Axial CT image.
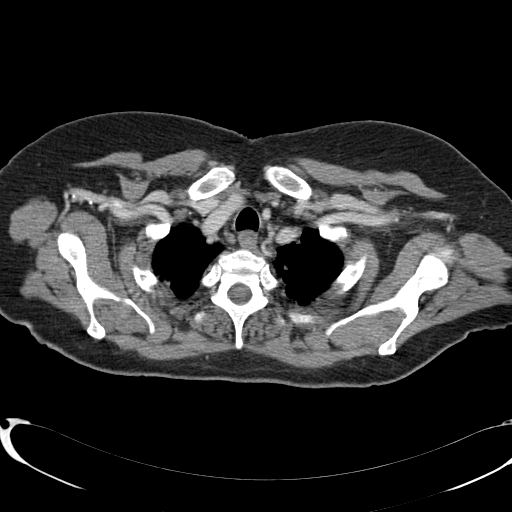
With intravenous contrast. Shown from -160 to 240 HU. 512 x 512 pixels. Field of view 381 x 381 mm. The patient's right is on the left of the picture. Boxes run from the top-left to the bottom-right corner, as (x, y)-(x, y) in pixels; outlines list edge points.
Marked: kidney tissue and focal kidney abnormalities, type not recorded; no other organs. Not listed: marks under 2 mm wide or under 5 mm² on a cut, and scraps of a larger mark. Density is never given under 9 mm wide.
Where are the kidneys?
This slice is roughly 23 cm above the level of the kidneys and shows no kidney.
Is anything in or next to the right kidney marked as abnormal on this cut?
No.
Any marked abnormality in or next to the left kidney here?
No.